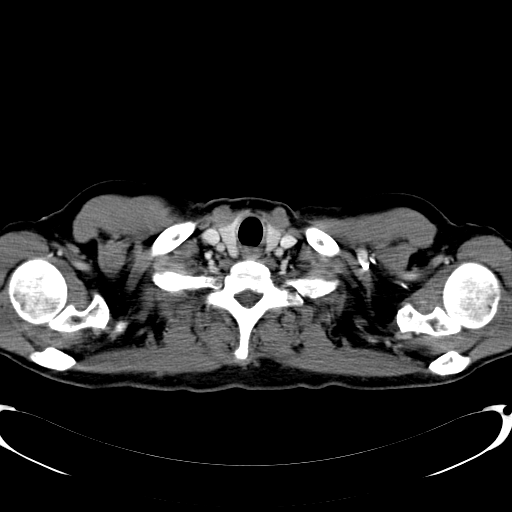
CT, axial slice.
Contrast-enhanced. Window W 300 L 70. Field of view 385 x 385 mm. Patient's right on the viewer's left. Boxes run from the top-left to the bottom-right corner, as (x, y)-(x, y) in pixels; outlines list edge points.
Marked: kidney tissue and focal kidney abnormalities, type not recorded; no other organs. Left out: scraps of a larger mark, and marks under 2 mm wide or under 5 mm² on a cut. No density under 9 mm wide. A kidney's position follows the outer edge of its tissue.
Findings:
The slice lies above the level of the kidneys, by roughly 31 cm; no kidney tissue is cut.